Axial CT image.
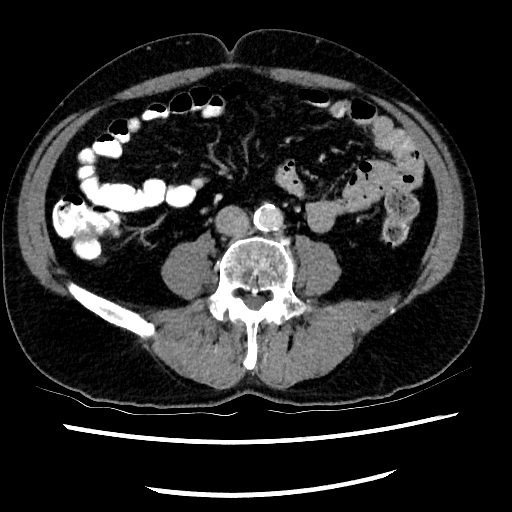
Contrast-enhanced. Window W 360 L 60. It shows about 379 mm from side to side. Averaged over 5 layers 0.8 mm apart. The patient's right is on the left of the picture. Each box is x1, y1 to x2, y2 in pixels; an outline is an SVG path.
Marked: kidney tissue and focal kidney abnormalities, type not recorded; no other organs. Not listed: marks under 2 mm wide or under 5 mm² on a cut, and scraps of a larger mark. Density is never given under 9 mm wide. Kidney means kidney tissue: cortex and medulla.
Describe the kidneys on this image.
This slice is about 3 cm below the level of the kidneys and shows no kidney.